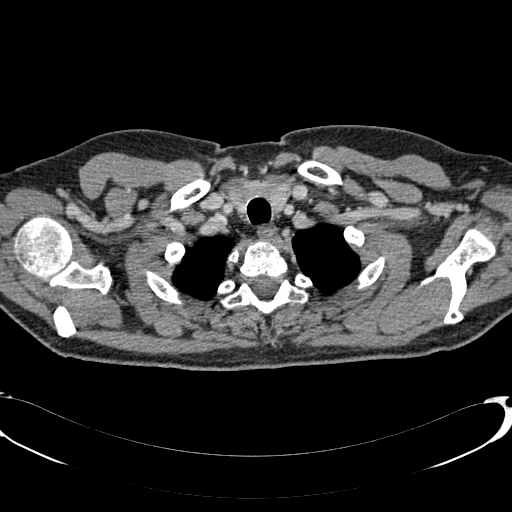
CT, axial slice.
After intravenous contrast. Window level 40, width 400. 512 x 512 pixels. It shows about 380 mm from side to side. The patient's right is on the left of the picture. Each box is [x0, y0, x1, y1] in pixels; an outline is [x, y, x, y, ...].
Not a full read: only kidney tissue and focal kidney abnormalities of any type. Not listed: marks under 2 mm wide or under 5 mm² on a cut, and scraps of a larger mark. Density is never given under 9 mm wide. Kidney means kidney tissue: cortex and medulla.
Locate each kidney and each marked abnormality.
This slice is roughly 24 cm above the level of the kidneys and shows no kidney.